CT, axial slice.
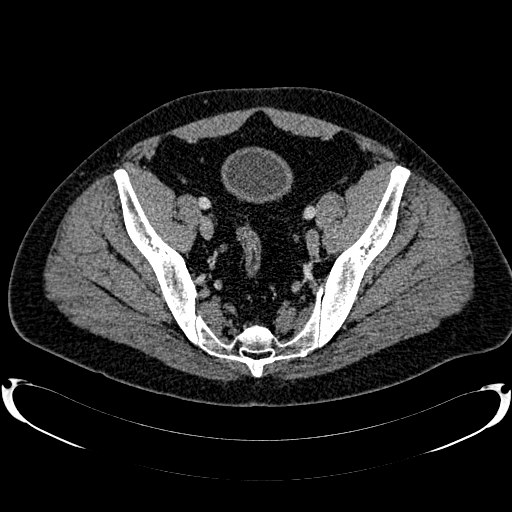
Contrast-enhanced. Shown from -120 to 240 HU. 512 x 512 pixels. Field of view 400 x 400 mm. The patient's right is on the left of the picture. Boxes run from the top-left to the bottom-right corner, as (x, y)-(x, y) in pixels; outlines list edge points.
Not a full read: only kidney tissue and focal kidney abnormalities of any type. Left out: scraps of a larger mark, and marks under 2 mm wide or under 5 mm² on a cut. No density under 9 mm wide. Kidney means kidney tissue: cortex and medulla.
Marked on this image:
No kidney is on this slice, which lies roughly 13 cm below the level of the kidneys.